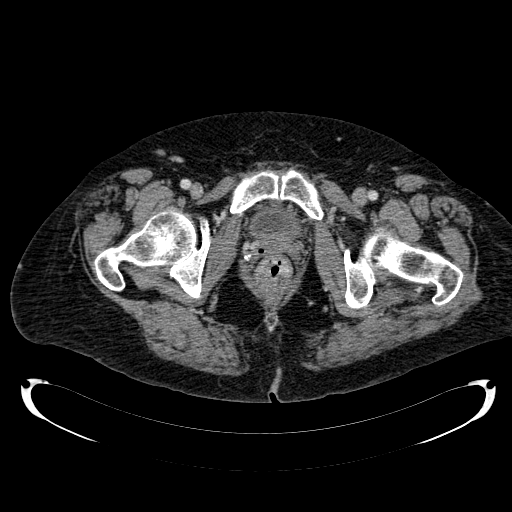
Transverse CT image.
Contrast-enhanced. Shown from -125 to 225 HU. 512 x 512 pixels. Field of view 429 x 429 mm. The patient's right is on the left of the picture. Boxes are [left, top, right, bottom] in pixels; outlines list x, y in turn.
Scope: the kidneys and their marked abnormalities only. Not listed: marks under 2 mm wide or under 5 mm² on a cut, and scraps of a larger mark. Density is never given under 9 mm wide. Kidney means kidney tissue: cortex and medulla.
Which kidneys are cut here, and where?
This slice is about 18 cm below the level of the kidney and shows no kidney.
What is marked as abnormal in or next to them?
None.